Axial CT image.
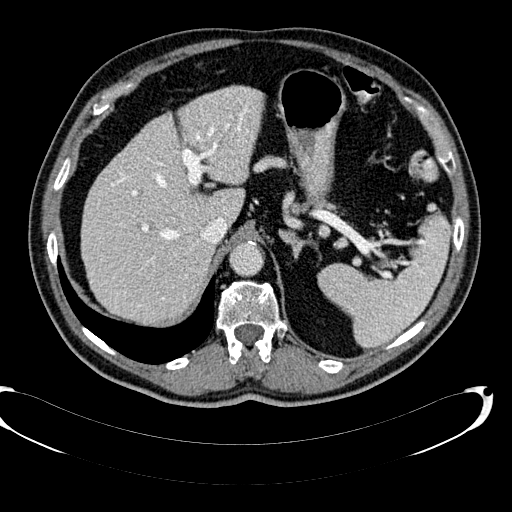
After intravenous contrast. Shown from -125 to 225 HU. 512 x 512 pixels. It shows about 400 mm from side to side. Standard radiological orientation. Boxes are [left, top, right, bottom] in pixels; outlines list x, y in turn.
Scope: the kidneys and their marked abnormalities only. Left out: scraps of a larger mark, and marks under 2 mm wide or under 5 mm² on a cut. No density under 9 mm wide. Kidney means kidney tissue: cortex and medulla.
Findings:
No kidney is on this slice, which lies less than 3 cm above the level of the kidney.